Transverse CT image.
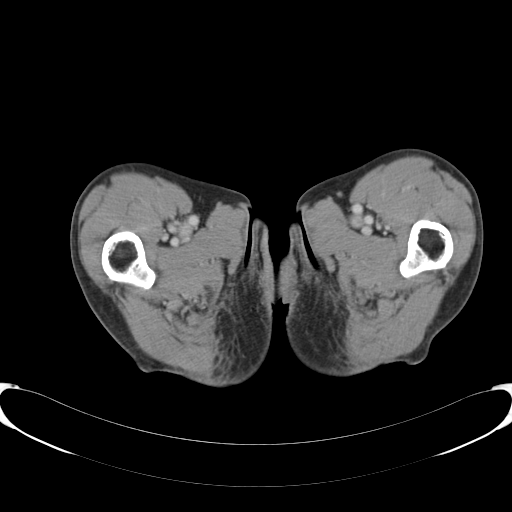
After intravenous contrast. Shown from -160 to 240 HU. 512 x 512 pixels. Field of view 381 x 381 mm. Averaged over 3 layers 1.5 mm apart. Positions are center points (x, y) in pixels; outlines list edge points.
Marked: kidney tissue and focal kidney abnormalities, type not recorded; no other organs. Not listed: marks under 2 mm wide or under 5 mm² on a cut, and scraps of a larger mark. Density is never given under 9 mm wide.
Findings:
No kidney is on this slice, which lies roughly 20 cm below the level of the kidneys.